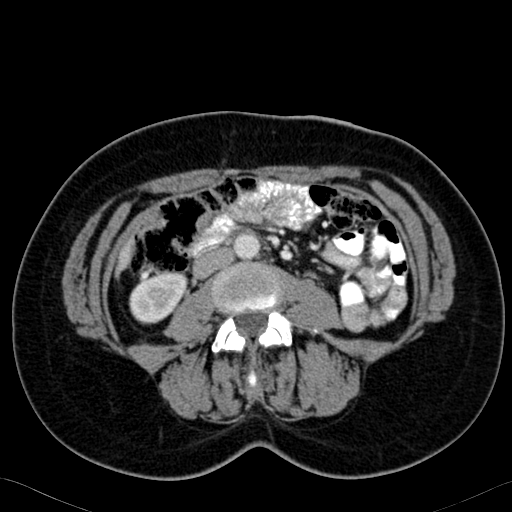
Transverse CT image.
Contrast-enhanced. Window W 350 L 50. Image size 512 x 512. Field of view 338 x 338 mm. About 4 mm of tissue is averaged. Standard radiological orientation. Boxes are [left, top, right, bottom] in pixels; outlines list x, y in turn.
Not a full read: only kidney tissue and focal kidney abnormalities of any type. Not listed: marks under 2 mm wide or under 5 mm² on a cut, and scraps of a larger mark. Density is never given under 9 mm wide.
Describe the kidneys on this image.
Right kidney tissue: [128, 270, 188, 325]; the slice crosses its lower third. No left kidney on this image.
No abnormality is recorded in the right kidney on this cut.